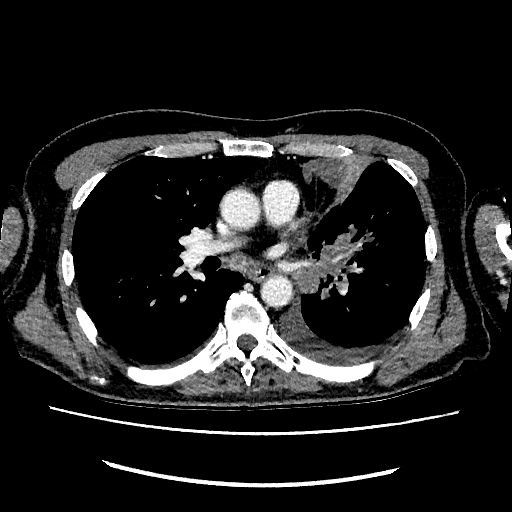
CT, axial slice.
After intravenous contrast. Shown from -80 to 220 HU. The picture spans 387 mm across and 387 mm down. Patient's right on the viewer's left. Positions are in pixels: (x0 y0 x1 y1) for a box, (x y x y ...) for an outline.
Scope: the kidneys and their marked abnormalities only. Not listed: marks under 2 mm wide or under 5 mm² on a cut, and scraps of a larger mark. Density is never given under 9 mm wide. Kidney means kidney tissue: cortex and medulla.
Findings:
No kidney is on this slice, which lies about 15 cm above the level of the kidney.